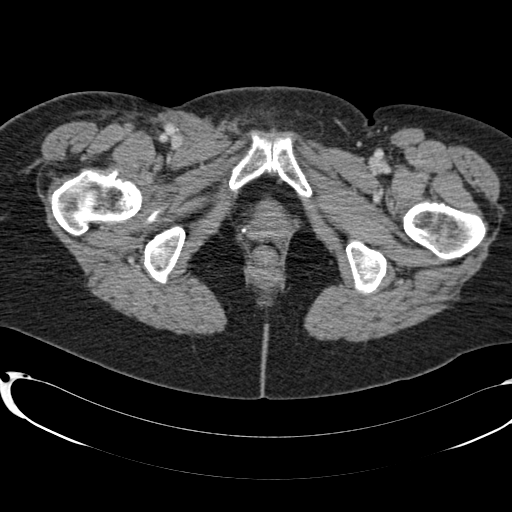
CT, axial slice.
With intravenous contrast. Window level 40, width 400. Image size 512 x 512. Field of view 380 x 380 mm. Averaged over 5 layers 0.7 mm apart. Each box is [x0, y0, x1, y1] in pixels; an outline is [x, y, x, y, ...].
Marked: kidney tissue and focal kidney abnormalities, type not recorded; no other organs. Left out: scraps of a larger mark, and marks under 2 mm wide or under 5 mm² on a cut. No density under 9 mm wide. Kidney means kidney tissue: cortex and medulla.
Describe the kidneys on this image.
No kidney is on this slice, which lies about 17 cm below the level of the kidneys.